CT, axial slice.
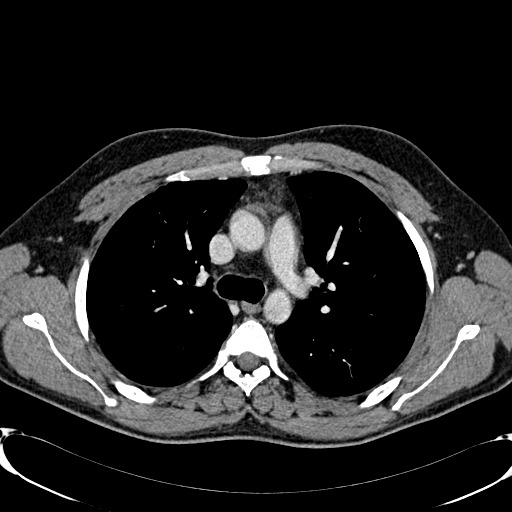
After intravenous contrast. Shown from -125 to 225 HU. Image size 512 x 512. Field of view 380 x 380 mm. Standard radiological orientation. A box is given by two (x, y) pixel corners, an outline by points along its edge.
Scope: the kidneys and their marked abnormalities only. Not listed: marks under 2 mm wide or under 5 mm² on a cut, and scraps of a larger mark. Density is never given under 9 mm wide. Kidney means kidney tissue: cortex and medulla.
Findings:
The slice lies above the level of the kidneys, by about 16 cm; no kidney tissue is cut.